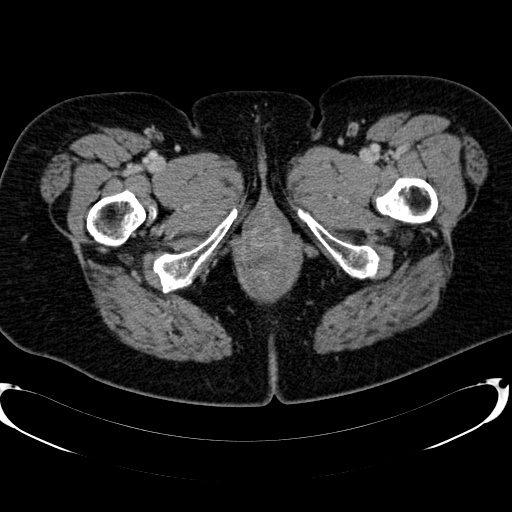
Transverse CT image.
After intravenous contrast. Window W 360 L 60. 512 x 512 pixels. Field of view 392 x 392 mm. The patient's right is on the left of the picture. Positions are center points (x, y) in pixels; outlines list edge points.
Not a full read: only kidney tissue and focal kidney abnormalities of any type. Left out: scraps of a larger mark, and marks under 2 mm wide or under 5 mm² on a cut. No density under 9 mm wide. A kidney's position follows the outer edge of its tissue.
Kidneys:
The slice lies below the level of the kidneys, by about 21 cm; no kidney tissue is cut.